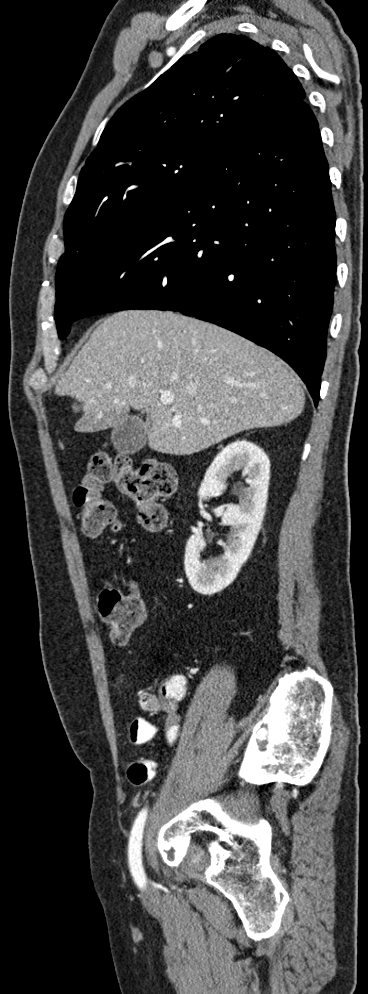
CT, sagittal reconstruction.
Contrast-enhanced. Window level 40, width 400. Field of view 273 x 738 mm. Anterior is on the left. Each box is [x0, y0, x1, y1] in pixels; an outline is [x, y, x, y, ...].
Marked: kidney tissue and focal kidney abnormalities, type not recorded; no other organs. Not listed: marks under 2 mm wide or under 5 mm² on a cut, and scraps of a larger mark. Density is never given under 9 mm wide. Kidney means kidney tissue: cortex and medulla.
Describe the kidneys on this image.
Right kidney tissue: outline [238, 440, 250, 441, 256, 444, 266, 454, 269, 459, 269, 486, 267, 488, 265, 515, 262, 521, 262, 528, 258, 533, 257, 540, 251, 551, 251, 554, 246, 562, 243, 564, 242, 568, 231, 585, 223, 591, 218, 592, 216, 594, 204, 595, 193, 590, 186, 576, 184, 567, 185, 549, 187, 542, 191, 536, 195, 532, 199, 532, 205, 541, 205, 547, 201, 554, 201, 556, 205, 560, 213, 560, 224, 552, 223, 545, 227, 542, 230, 528, 223, 524, 223, 512, 228, 506, 235, 506, 239, 503, 240, 498, 248, 485, 246, 482, 246, 477, 243, 474, 242, 470, 237, 470, 233, 472, 227, 478, 223, 490, 220, 494, 215, 497, 201, 496, 200, 488, 203, 482, 204, 475, 217, 454, 229, 444].
No focal abnormality is recorded in the right kidney on this cut.